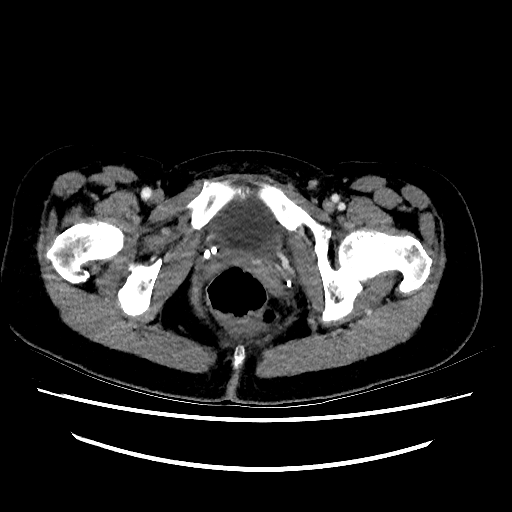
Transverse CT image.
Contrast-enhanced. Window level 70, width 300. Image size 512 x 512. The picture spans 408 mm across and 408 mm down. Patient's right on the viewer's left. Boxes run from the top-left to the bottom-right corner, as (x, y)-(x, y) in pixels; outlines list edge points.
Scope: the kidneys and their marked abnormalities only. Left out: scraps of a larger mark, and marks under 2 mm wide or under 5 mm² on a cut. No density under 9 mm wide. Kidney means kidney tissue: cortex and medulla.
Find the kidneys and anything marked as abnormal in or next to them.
No kidney is on this slice, which lies roughly 21 cm below the level of the kidneys.